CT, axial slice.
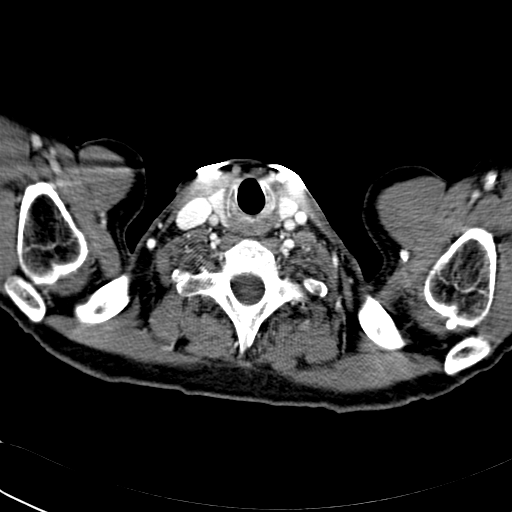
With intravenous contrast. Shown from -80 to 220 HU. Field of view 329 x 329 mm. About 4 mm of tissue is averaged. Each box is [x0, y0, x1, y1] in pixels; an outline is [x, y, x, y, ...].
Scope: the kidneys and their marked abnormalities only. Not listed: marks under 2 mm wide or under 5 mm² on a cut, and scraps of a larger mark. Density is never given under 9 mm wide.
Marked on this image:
This slice is roughly 29 cm above the level of the kidney and shows no kidney.